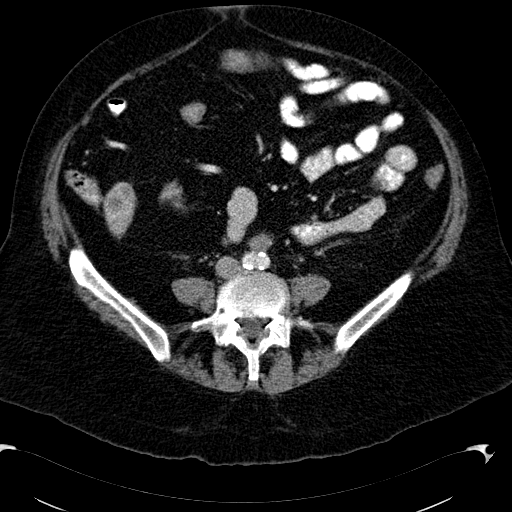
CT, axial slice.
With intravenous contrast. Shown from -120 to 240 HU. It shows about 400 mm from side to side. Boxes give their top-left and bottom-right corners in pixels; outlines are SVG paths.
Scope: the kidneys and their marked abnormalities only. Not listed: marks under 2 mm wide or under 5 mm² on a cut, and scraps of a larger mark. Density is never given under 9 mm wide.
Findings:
No kidney is on this slice, which lies roughly 3 cm below the level of the kidneys.